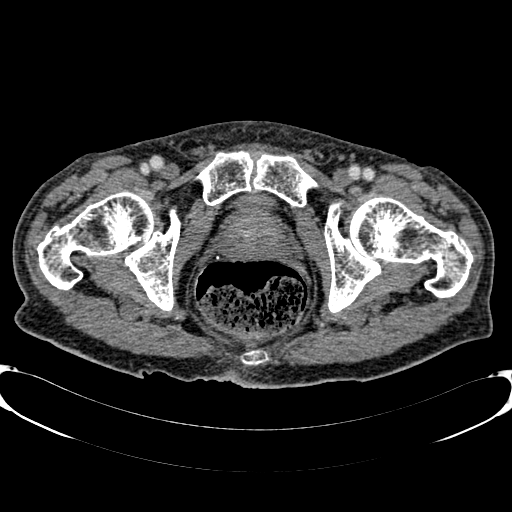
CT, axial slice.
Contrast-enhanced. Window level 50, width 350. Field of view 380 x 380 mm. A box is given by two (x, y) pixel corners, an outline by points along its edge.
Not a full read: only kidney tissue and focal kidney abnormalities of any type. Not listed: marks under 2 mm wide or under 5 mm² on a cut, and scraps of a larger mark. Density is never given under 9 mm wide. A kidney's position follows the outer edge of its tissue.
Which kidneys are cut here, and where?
No kidney is on this slice, which lies roughly 21 cm below the level of the kidneys.
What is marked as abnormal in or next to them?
None.